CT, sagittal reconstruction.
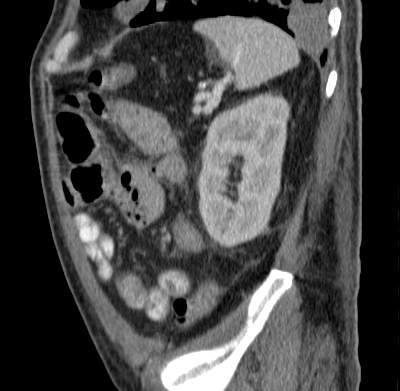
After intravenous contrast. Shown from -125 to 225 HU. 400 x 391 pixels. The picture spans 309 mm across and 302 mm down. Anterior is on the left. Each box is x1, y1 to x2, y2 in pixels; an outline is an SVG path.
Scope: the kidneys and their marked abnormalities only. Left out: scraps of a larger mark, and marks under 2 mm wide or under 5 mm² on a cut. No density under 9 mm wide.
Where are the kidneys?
The left renal parenchyma is at x1=196 y1=92 x2=292 y2=250.
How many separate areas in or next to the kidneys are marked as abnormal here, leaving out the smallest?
None.
The left kidney shows no marked lesion here.